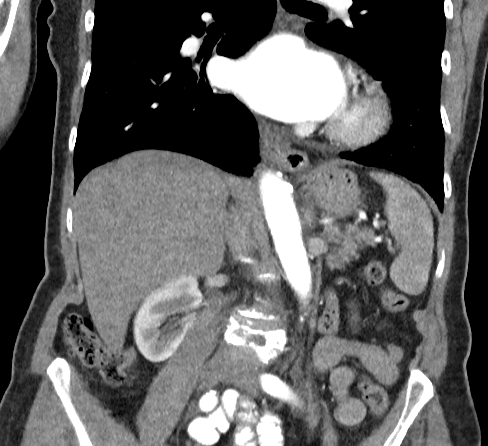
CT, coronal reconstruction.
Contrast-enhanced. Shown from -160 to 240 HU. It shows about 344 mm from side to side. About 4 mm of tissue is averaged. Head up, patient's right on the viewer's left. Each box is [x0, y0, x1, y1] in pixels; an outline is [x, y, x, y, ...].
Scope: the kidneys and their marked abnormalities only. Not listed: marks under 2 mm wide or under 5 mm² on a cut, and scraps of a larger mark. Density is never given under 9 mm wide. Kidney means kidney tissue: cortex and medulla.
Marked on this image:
Right kidney tissue: outline [188, 278, 194, 279, 197, 282, 198, 289, 203, 300, 200, 304, 191, 309, 196, 315, 185, 333, 177, 349, 163, 361, 153, 362, 147, 359, 138, 348, 135, 336, 136, 329, 134, 318, 144, 301, 151, 294, 171, 284, 174, 281]. No left kidney on this image.
No abnormality is recorded in the right kidney on this cut.